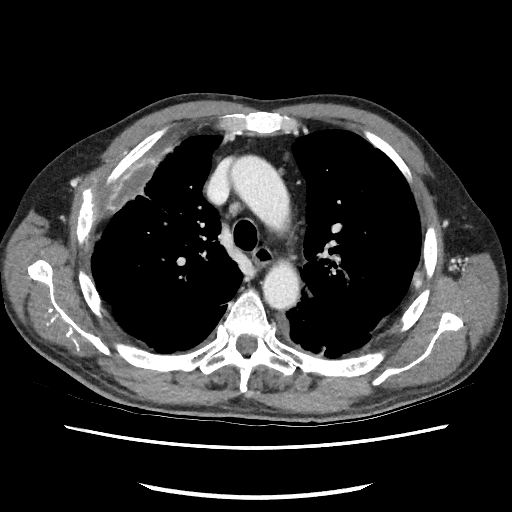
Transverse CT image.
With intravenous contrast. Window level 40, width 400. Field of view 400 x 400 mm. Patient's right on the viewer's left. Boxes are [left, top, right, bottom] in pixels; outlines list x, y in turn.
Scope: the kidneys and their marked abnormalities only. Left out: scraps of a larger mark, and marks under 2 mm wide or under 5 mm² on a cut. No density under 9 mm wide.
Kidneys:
The slice lies above the level of the kidneys, by roughly 16 cm; no kidney tissue is cut.